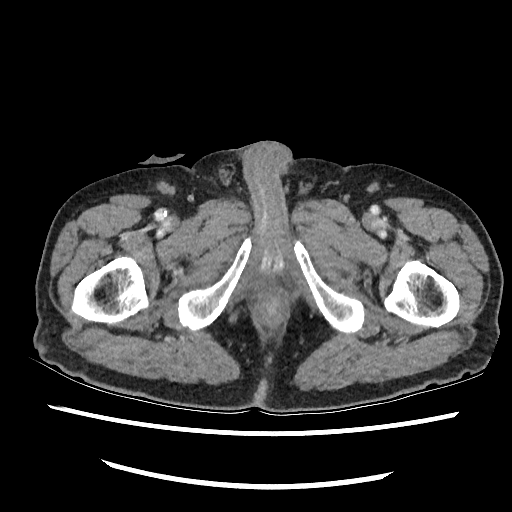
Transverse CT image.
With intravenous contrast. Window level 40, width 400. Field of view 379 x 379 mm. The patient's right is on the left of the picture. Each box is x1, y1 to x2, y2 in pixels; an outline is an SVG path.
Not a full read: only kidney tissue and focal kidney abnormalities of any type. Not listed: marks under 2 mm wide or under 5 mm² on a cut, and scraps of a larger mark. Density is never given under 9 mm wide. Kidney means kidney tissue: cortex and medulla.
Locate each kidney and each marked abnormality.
No kidney is on this slice, which lies roughly 24 cm below the level of the kidneys.